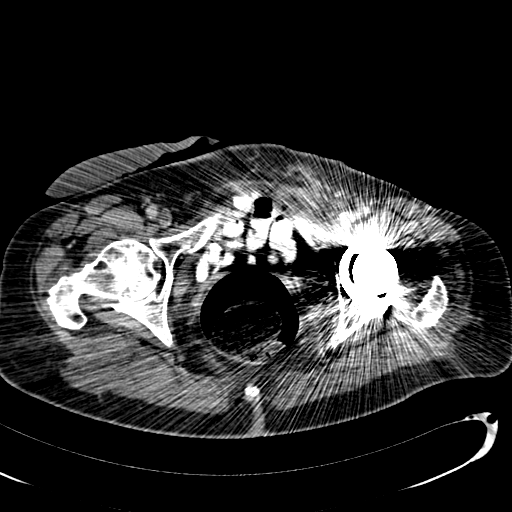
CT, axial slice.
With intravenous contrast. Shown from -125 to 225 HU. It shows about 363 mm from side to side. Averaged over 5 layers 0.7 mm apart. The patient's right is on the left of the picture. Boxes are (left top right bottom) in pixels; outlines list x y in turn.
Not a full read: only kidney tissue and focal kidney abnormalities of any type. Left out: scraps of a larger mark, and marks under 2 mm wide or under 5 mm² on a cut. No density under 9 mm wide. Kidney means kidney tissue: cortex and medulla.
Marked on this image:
No kidney is on this slice, which lies roughly 14 cm below the level of the kidneys.